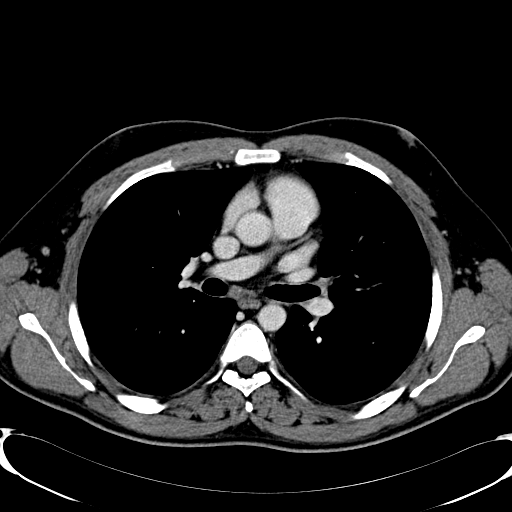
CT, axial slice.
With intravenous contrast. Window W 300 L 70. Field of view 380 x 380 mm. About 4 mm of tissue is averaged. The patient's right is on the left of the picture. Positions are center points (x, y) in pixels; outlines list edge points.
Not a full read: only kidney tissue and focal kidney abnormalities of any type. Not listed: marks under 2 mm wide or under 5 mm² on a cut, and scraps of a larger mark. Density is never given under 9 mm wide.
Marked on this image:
No kidney is on this slice, which lies roughly 14 cm above the level of the kidneys.